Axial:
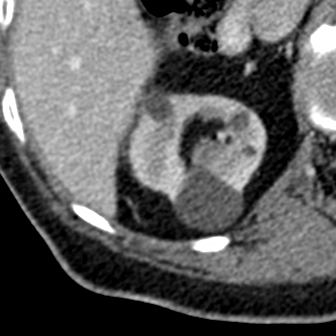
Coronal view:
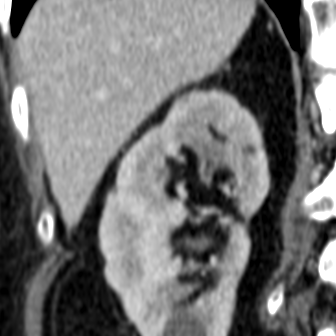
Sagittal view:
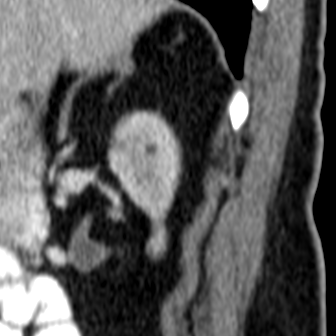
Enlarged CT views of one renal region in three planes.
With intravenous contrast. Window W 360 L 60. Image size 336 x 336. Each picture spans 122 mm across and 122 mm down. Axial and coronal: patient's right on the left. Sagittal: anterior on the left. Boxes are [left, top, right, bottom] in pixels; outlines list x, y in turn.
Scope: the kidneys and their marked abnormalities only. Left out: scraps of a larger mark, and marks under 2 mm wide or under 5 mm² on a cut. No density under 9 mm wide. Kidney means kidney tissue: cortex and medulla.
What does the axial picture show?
Right kidney tissue: outline [167, 94, 186, 94, 192, 97, 202, 96, 204, 98, 223, 98, 233, 103, 243, 105, 249, 109, 263, 125, 265, 129, 265, 151, 262, 156, 261, 163, 243, 186, 243, 193, 235, 192, 203, 166, 197, 166, 192, 171, 190, 178, 186, 182, 186, 186, 179, 195, 175, 203, 175, 207, 172, 208, 168, 199, 161, 192, 153, 190, 138, 178, 134, 171, 133, 161, 131, 158, 131, 142, 133, 140, 136, 126, 144, 110, 152, 118, 160, 122, 164, 122, 166, 118, 173, 113], cut through its upper pole.
- The right kidney has a focal abnormality of 14 x 10 mm, anterolateral part, outline [155, 87, 158, 87, 169, 98, 171, 103, 171, 109, 173, 111, 173, 114, 169, 118, 167, 118, 165, 122, 159, 122, 157, 120, 151, 118, 148, 115, 145, 108, 140, 100, 142, 98, 142, 91, 146, 90, 148, 92]; average density 0 HU, close to water in density.
- Focal abnormality of the right kidney, posterior part, 26 x 25 mm, outline [196, 166, 204, 166, 223, 183, 231, 187, 236, 192, 241, 192, 243, 194, 243, 214, 232, 225, 219, 231, 205, 232, 191, 229, 181, 223, 179, 217, 175, 213, 175, 202, 186, 185, 186, 181, 190, 177, 192, 170]; mean about 10 HU, near water density.
- The right kidney has a focal abnormality of 7 x 6 mm, anteromedial part, at [228, 111, 249, 133].
- Right renal focal abnormality, at [241, 144, 258, 157]; smaller than 5 mm in this plane.
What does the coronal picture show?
Right kidney tissue: in two parts, outline [200, 90, 224, 91, 249, 109, 262, 134, 262, 142, 268, 161, 271, 181, 261, 206, 256, 213, 250, 217, 240, 212, 242, 206, 241, 196, 236, 192, 232, 182, 231, 171, 223, 163, 223, 159, 221, 157, 199, 156, 192, 149, 184, 148, 181, 150, 179, 156, 173, 157, 170, 160, 166, 183, 166, 195, 177, 209, 182, 219, 180, 228, 172, 241, 178, 272, 178, 300, 176, 316, 169, 323, 165, 335, 139, 335, 126, 312, 125, 306, 106, 278, 105, 258, 102, 253, 99, 238, 100, 223, 107, 198, 117, 191, 116, 180, 126, 153, 157, 124, 168, 116, 176, 102, 184, 96] and outline [238, 229, 244, 233, 251, 245, 247, 253, 247, 262, 238, 281, 234, 296, 231, 324, 226, 335, 205, 335, 199, 319, 187, 311, 218, 280, 232, 236] (cut off by the picture's edge).
Focal abnormality of the right kidney, at [107, 184, 121, 196]; smaller than 5 mm in this plane.
Right renal focal abnormality, outline [179, 309, 184, 309, 189, 313, 195, 314, 199, 318, 204, 329, 205, 335, 165, 335, 167, 325, 170, 320, 177, 314]; cut off by the picture's edge.
Right renal focal abnormality, at [242, 142, 257, 159]; smaller than 5 mm in this plane.
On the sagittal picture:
The right renal parenchyma is at [105, 108, 181, 223].
- Right renal focal abnormality, at [145, 143, 157, 158]; smaller than 5 mm in this plane.
Axial [241, 144, 258, 157], coronal [242, 142, 257, 159] and sagittal [145, 143, 157, 158] show the same focal abnormality: right kidney, medial upper pole, axial size under 5 mm.